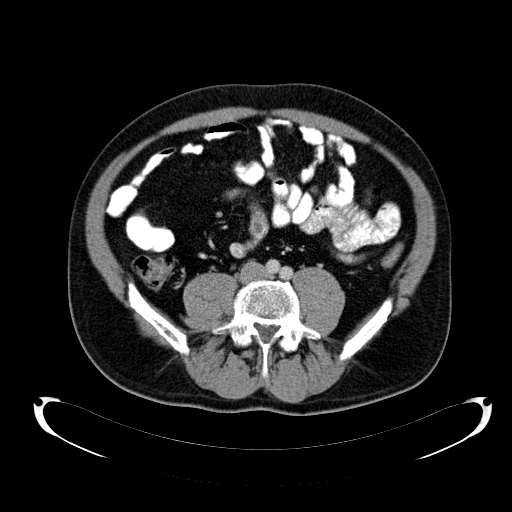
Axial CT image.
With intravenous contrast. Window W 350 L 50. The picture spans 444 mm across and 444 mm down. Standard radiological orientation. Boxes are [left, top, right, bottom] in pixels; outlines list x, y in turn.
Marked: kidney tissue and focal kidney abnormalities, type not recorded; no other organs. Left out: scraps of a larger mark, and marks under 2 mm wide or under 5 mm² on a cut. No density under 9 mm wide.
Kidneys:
No kidney is on this slice, which lies about 3 cm below the level of the kidneys.